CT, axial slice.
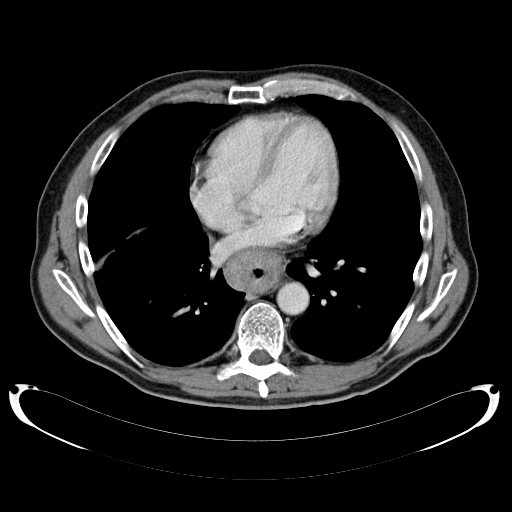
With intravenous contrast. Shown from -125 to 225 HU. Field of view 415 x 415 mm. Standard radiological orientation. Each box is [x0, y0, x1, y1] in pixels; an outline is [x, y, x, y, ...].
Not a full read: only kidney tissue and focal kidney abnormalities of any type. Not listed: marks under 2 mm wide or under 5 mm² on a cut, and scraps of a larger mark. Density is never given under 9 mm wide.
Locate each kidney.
The slice lies above the level of the kidneys, by roughly 10 cm; no kidney tissue is cut.
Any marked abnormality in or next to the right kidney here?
No.
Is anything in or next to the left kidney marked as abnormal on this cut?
No.